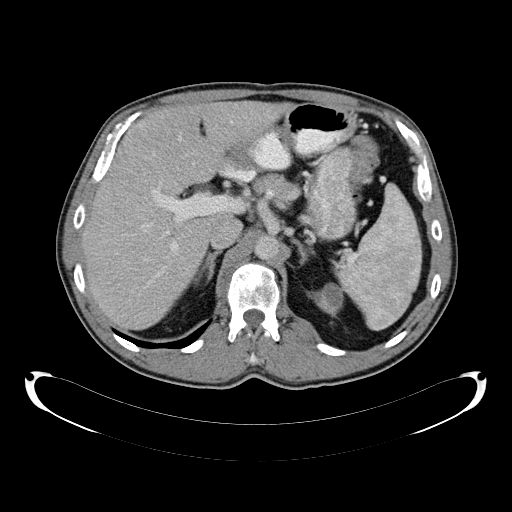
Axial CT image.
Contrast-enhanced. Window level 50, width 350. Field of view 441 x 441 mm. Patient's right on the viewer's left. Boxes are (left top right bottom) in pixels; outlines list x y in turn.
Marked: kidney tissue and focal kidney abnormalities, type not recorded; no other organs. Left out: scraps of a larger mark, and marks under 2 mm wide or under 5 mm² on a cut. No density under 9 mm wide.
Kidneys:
This cut lies at the very end of the right kidney. Left kidney tissue: outline (322 289 324 289 325 298 332 305 341 304 336 317 332 317 328 313 326 313 320 309 313 299 313 294); the slice crosses its upper pole.
Focal abnormality of the left kidney, anterolateral part, 20 by 15 mm, at (323 282 343 306); attenuation near 30 HU.